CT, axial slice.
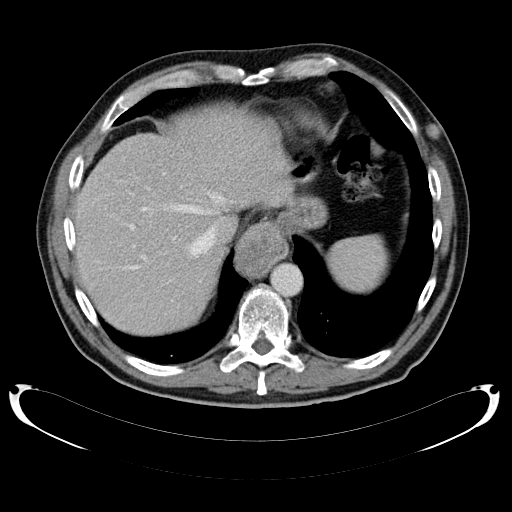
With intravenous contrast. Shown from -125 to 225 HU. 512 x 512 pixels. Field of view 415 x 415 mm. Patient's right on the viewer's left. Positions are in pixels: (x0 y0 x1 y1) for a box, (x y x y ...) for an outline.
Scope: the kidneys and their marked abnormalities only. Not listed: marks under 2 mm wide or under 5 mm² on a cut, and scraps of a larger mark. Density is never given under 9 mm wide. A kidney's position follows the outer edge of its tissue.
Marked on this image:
The slice lies above the level of the kidneys, by about 5 cm; no kidney tissue is cut.